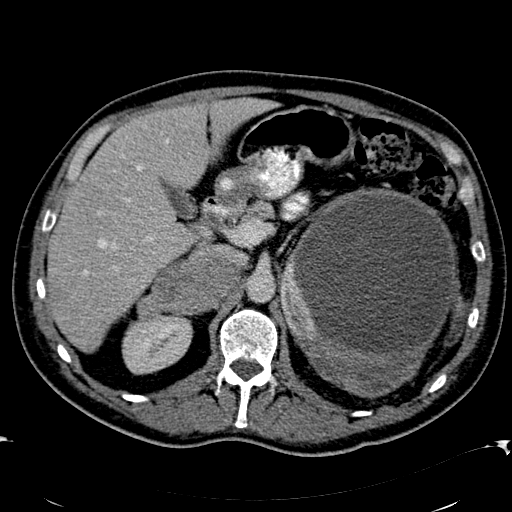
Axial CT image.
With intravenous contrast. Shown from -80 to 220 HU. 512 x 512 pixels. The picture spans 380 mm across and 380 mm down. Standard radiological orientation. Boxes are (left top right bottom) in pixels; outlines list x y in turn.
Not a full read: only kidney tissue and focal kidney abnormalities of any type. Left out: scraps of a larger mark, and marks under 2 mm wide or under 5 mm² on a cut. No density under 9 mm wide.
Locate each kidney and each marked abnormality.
Right kidney tissue: outline (158 317 166 319 185 320 191 324 192 339 190 345 186 352 171 365 151 374 133 374 131 372 133 371 132 371 129 371 131 369 125 364 124 361 124 339 129 330 135 324), at the level of its upper pole. Left kidney tissue: outline (295 250 295 271 304 304 312 318 316 330 333 345 353 353 388 354 415 348 426 342 437 332 428 355 404 386 383 397 368 397 353 394 327 380 317 371 306 358 300 349 286 320 281 299 281 283).
126 mm focal lesion of the left kidney, outline (357 192 392 192 407 196 422 205 438 219 444 227 453 247 453 252 456 259 456 276 448 305 437 331 427 342 416 348 389 354 360 354 352 353 336 347 328 342 316 331 312 319 304 305 295 272 296 250 302 234 316 213 323 206 340 197); about 15 HU inside, near water density.
No focal lesion is recorded in the right kidney on this cut.